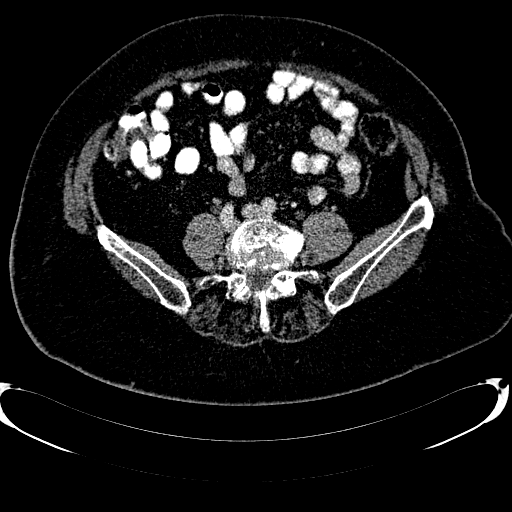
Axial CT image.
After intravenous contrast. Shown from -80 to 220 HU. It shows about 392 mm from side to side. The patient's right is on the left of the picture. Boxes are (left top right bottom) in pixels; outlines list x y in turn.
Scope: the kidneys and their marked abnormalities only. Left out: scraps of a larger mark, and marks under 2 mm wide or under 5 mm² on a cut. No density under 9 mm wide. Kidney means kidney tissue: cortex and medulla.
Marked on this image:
This slice is about 4 cm below the level of the kidneys and shows no kidney.